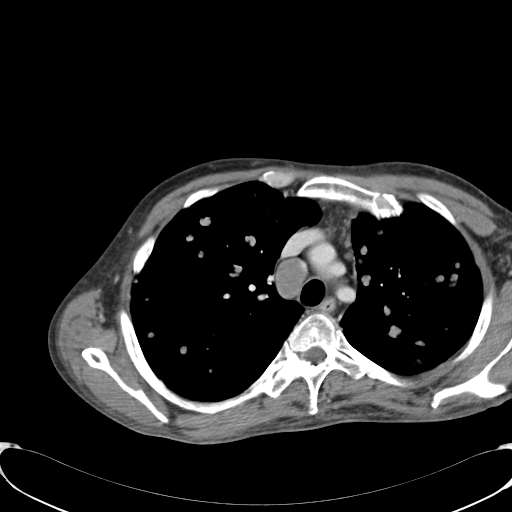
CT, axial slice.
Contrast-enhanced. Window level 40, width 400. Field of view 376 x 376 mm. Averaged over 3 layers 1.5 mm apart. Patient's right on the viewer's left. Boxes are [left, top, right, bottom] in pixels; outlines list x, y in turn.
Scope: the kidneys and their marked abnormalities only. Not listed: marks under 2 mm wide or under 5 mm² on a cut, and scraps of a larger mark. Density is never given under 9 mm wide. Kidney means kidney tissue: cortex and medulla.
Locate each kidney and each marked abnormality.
No kidney is on this slice, which lies roughly 19 cm above the level of the kidneys.